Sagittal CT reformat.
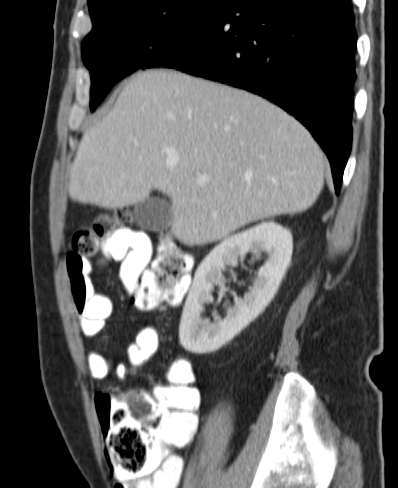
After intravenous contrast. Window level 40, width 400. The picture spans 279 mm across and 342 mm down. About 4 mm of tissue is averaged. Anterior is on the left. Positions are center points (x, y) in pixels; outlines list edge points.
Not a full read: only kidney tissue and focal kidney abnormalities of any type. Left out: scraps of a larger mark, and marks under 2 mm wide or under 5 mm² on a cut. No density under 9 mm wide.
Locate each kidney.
Right kidney tissue: outline (261, 222) (273, 222) (275, 224) (279, 224) (284, 228) (288, 229) (291, 235) (292, 247) (290, 267) (287, 269) (287, 272) (284, 275) (284, 279) (281, 282) (277, 293) (274, 296) (273, 300) (261, 314) (243, 331) (237, 336) (235, 336) (233, 340) (224, 345) (221, 349) (218, 349) (213, 353) (200, 354) (188, 352) (183, 348) (183, 346) (180, 343) (179, 327) (182, 318) (183, 308) (192, 288) (193, 279) (197, 268) (205, 257) (220, 242) (236, 233) (240, 233).
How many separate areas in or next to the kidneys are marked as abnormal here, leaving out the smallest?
None to list on this cut.